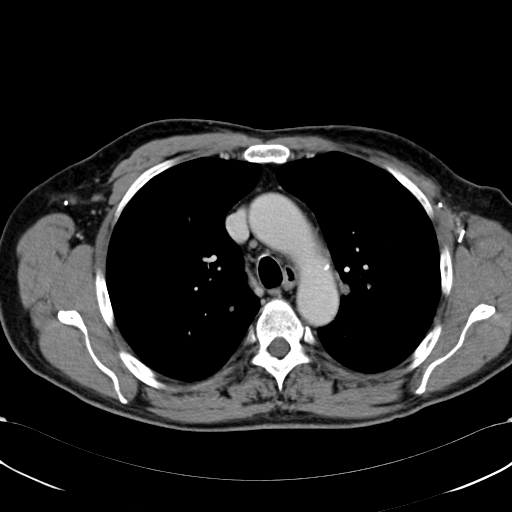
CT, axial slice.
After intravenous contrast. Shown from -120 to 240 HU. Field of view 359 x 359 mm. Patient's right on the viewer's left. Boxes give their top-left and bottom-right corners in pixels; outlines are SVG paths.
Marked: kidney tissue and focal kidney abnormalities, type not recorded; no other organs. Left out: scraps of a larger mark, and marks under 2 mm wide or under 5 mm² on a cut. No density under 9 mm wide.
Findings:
This slice is about 21 cm above the level of the kidneys and shows no kidney.